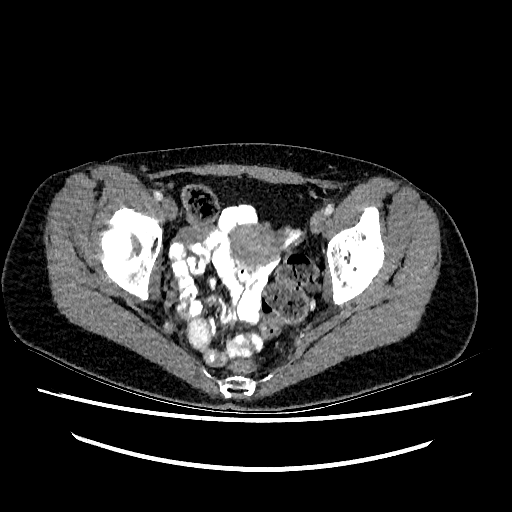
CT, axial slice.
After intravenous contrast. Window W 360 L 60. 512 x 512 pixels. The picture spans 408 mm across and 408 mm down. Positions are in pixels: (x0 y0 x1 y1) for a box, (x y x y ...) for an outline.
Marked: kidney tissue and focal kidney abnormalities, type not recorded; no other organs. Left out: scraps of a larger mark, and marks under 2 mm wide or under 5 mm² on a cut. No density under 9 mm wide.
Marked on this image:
This slice is about 16 cm below the level of the kidneys and shows no kidney.